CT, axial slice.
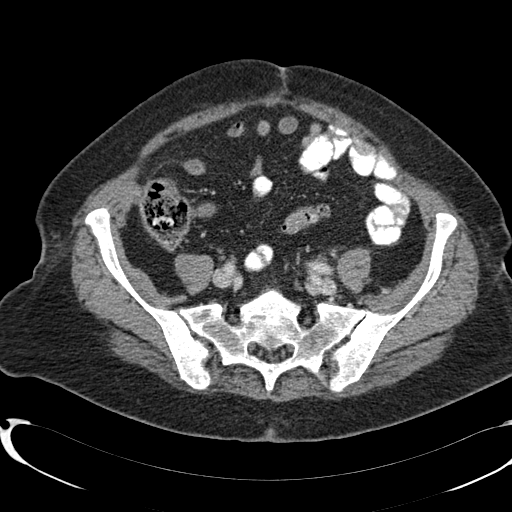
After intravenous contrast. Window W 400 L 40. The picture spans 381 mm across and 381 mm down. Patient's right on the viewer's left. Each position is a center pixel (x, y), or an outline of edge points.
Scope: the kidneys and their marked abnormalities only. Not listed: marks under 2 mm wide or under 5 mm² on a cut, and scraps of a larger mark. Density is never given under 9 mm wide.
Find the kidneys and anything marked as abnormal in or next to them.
The slice lies below the level of the kidneys, by about 6 cm; no kidney tissue is cut.